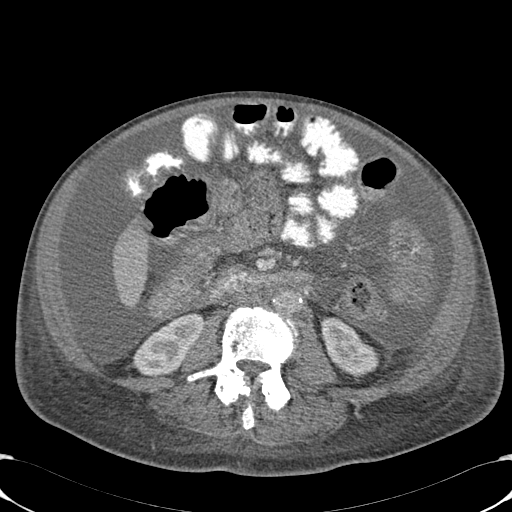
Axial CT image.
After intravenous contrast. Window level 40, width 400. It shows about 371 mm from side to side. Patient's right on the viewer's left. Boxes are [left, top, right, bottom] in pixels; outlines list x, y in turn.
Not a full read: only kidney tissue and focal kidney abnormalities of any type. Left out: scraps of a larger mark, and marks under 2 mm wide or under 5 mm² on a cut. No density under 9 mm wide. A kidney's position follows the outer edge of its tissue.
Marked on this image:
Right kidney tissue: outline [188, 315, 199, 315, 203, 317, 204, 326, 200, 337, 197, 339, 196, 343, 190, 347, 181, 366, 174, 373, 160, 375, 159, 377, 149, 377, 148, 375, 142, 374, 135, 367, 134, 364, 134, 357, 137, 354, 138, 349, 144, 344, 144, 342, 150, 335, 156, 333, 161, 328, 165, 327, 167, 324, 173, 322, 179, 317], at the level of its lower pole. Left kidney tissue: outline [329, 319, 338, 320, 351, 327, 356, 332, 359, 338, 375, 353, 377, 357, 377, 365, 374, 370, 363, 374, 349, 374, 335, 364, 329, 355, 327, 346, 323, 338, 323, 326, 325, 322], cut through its lower pole.
No focal lesion is recorded in either kidney on this cut.